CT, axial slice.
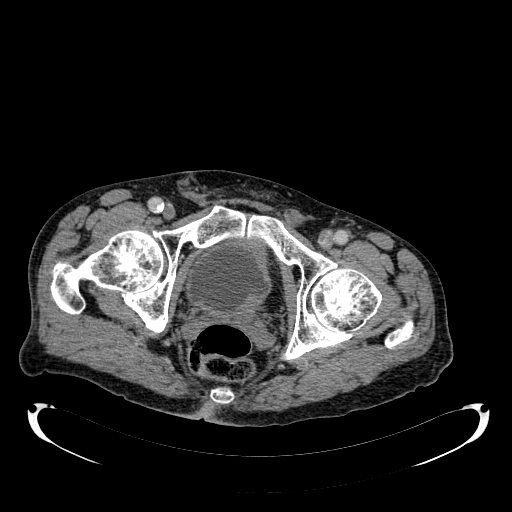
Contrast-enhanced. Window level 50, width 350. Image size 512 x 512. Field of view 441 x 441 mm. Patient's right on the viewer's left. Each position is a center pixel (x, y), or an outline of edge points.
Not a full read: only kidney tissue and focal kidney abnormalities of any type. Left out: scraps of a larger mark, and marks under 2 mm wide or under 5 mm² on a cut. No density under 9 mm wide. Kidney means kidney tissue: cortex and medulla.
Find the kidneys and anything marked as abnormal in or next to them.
No kidney is on this slice, which lies about 14 cm below the level of the kidneys.